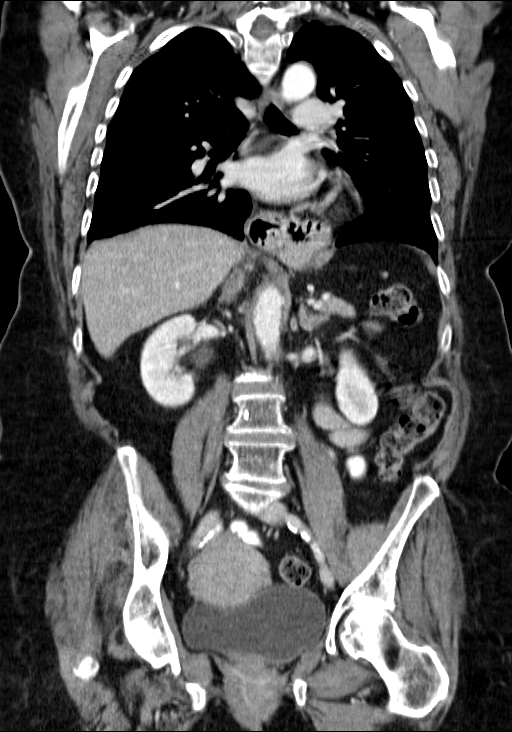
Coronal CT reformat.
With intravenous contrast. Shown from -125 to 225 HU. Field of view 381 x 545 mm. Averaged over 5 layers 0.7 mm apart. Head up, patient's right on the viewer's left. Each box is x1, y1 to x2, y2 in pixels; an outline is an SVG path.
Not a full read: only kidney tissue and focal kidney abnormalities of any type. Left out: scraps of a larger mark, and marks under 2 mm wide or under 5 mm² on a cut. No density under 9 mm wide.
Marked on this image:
Right kidney tissue: outline M183 315L194 317L196 328L194 334L191 337L187 340L181 341L177 345L176 362L185 373L191 375L194 381V390L191 397L184 404L176 406L163 405L157 402L145 387L141 375L142 354L146 342L156 329L167 321Z. Left kidney tissue: outline M343 353L352 354L356 362L366 372L377 394L378 409L374 419L365 427L351 423L341 412L338 404L336 395L337 376L340 370V359Z.
No focal lesion is recorded in either kidney on this cut.